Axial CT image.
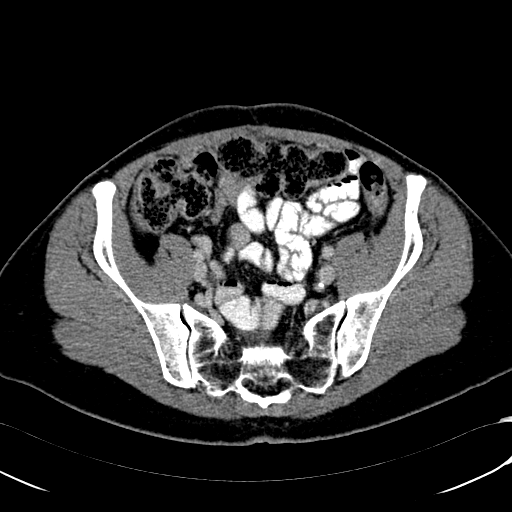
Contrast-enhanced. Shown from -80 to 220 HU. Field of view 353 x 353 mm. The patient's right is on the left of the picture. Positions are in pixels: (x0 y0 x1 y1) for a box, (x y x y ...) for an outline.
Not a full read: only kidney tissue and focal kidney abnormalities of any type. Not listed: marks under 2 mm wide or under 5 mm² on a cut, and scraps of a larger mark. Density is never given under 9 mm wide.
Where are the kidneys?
This slice is roughly 9 cm below the level of the kidneys and shows no kidney.
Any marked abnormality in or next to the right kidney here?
No.
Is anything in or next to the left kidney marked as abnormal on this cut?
No.